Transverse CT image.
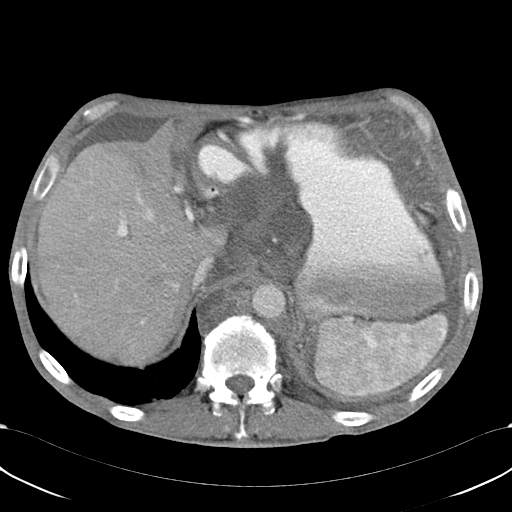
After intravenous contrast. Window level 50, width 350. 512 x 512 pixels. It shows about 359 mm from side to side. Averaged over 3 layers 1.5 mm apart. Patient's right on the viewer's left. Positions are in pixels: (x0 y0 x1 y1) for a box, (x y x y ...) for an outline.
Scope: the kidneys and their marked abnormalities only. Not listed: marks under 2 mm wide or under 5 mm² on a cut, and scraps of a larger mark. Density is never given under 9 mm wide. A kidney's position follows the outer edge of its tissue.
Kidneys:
This slice is roughly 3 cm above the level of the kidney and shows no kidney.